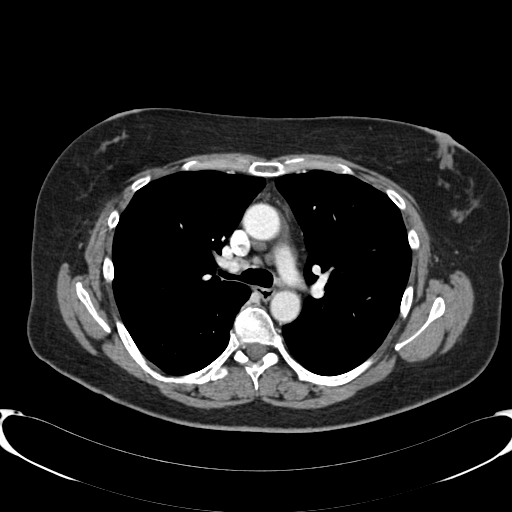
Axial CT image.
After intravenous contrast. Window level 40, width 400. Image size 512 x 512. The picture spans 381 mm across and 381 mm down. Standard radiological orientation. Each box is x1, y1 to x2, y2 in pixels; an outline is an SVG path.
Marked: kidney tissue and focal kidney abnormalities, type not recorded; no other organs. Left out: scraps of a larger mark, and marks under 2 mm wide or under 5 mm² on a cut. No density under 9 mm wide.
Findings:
The slice lies above the level of the kidneys, by roughly 18 cm; no kidney tissue is cut.